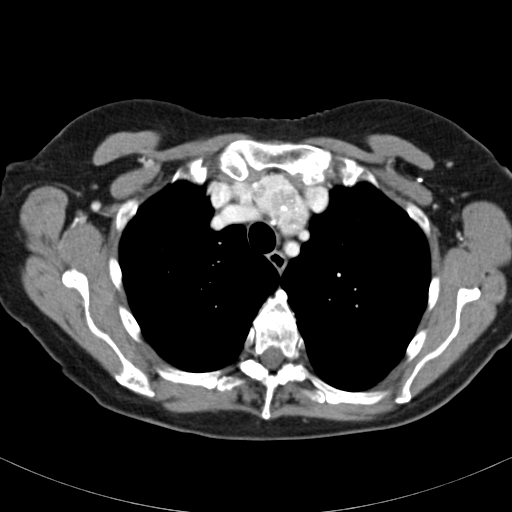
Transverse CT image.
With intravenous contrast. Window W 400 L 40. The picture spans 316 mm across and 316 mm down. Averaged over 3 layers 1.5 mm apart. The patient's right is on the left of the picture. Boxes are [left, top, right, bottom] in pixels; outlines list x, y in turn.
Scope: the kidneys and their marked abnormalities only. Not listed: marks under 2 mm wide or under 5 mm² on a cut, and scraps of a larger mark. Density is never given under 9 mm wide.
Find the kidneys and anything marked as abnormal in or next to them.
No kidney is on this slice, which lies about 15 cm above the level of the kidneys.